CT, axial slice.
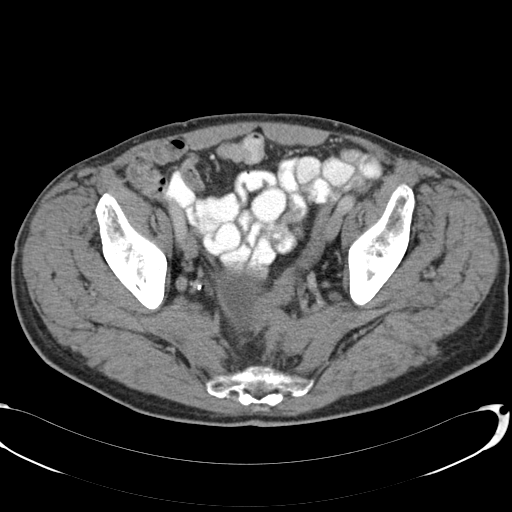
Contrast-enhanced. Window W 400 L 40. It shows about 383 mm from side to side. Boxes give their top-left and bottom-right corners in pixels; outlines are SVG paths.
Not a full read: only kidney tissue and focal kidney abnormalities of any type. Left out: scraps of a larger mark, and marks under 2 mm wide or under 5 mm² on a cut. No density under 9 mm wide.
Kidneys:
No kidney is on this slice, which lies about 6 cm below the level of the kidneys.